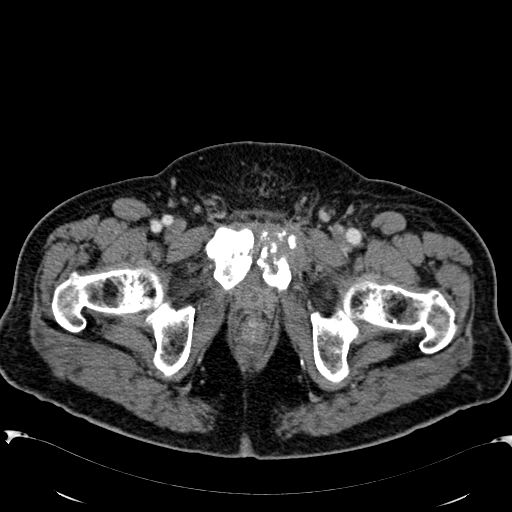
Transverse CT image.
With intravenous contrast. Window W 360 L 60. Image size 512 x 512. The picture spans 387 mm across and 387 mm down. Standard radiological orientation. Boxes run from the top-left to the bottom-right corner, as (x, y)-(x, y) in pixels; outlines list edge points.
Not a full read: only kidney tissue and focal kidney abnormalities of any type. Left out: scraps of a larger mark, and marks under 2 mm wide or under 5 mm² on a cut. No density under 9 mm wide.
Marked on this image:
This slice is about 20 cm below the level of the kidneys and shows no kidney.